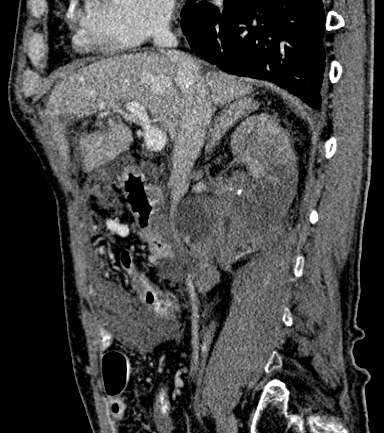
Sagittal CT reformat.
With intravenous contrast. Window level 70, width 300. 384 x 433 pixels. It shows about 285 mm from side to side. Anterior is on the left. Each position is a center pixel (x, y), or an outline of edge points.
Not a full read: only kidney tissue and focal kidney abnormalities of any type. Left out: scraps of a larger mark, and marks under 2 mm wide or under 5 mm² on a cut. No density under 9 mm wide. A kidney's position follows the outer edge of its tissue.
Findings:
Right kidney tissue: in two parts, outline (257, 115) (270, 116) (268, 120) (272, 124) (288, 133) (296, 148) (297, 153) (295, 156) (295, 159) (298, 168) (293, 169) (279, 164) (272, 165) (264, 171) (264, 175) (254, 177) (247, 181) (237, 183) (236, 181) (240, 179) (250, 169) (250, 168) (246, 164) (236, 161) (237, 157) (231, 151) (233, 138) (235, 133) (247, 120) (252, 119) (254, 116) and center (267, 237).
- Abnormality of the right kidney, 71 x 56 mm, outline (278, 164) (297, 169) (297, 180) (290, 190) (293, 193) (290, 210) (285, 218) (288, 224) (287, 228) (276, 239) (229, 238) (220, 220) (220, 217) (225, 212) (225, 203) (214, 193) (229, 185) (245, 181) (252, 177) (263, 175) (264, 170) (267, 166); mean about 30 HU.